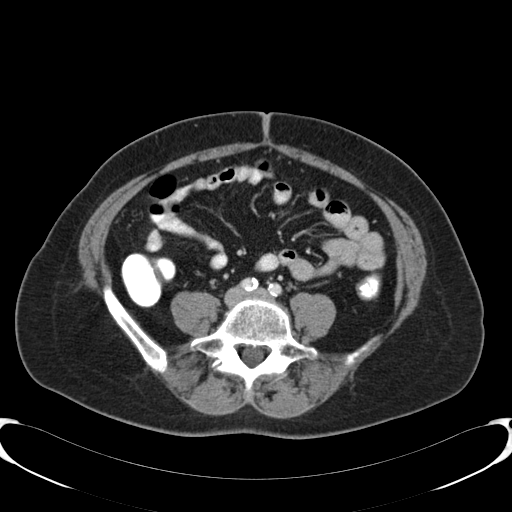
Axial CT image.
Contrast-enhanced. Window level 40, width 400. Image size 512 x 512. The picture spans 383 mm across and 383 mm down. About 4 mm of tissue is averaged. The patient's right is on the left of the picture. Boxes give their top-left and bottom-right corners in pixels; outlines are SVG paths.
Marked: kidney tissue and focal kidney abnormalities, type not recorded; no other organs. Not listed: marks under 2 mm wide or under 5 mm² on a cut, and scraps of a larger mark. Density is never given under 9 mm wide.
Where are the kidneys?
No kidney is on this slice, which lies roughly 3 cm below the level of the kidneys.
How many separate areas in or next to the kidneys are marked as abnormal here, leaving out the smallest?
None.